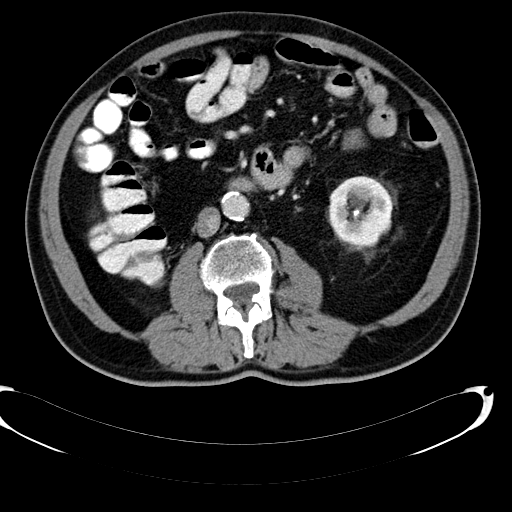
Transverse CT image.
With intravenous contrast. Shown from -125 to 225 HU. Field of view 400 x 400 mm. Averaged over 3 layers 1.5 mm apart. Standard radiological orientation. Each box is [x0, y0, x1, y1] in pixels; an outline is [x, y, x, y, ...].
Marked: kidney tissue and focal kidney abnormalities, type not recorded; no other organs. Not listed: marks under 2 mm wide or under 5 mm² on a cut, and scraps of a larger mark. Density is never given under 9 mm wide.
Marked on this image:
The right kidney is absent. The left renal parenchyma is at [327, 174, 394, 249], at the level of its lower pole.